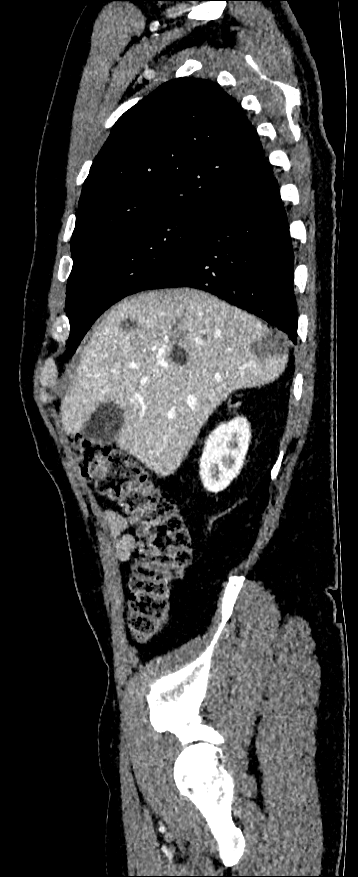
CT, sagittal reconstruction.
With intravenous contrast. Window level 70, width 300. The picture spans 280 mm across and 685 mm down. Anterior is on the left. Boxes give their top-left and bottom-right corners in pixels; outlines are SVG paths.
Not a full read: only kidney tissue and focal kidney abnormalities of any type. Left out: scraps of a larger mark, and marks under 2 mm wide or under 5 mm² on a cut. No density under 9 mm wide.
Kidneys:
Right kidney x1=198 y1=414 x2=253 y2=495.
No focal abnormality is recorded in the right kidney on this cut.